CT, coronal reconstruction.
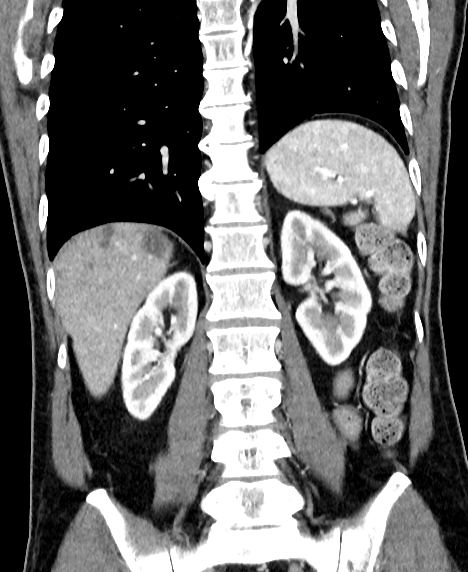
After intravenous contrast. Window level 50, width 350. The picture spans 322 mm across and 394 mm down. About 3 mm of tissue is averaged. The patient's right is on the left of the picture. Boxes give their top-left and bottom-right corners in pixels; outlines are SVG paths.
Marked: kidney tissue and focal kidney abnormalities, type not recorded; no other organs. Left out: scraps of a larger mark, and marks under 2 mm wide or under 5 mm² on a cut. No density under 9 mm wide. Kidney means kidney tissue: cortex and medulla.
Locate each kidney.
The right renal parenchyma is at x1=120 y1=269 x2=200 y2=422. The left renal parenchyma is at x1=279 y1=208 x2=373 y2=368.
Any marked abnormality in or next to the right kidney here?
No. No focal abnormality is marked in the right kidney on this image.
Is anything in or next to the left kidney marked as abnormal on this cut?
None to list on this cut.